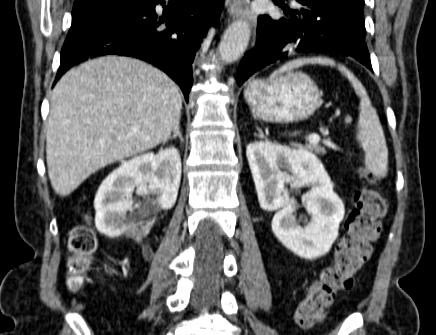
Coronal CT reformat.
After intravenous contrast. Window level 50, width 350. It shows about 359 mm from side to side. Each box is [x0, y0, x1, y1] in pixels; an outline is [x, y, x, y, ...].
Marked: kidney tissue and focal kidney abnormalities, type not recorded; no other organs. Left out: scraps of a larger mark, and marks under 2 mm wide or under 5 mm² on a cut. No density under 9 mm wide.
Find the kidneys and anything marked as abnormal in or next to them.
Right kidney tissue: [92, 145, 184, 240]. Left kidney tissue: [244, 138, 347, 260].
No lesion is recorded in either kidney on this cut.